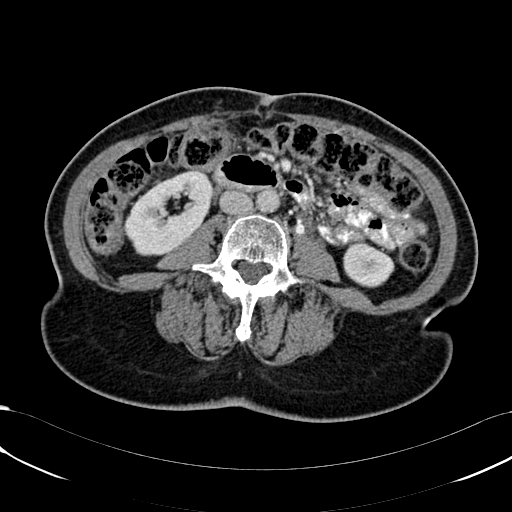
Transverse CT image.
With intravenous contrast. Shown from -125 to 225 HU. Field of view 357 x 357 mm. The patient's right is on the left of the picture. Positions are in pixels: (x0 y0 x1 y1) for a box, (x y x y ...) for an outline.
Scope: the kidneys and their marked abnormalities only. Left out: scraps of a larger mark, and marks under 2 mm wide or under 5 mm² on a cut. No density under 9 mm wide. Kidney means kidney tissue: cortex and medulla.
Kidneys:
The right renal parenchyma is at (123 170 214 257). Left kidney tissue: (342 242 395 289), at the level of its lower pole.
No focal abnormality is marked in either kidney on this image.